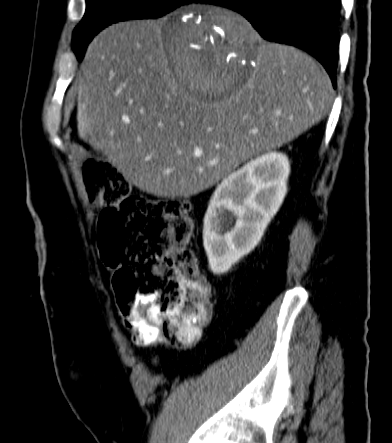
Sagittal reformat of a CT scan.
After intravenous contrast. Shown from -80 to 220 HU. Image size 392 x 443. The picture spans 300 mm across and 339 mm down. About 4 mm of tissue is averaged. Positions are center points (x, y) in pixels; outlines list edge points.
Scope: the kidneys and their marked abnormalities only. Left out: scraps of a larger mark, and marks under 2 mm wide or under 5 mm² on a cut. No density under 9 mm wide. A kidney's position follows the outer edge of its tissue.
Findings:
Right kidney tissue: outline (268, 152) (280, 152) (285, 154) (290, 163) (290, 174) (287, 180) (287, 192) (283, 202) (279, 210) (267, 226) (266, 231) (257, 247) (248, 255) (243, 257) (227, 272) (222, 274) (215, 274) (210, 269) (209, 260) (207, 258) (203, 244) (203, 224) (211, 197) (216, 186) (230, 173) (240, 168) (242, 165) (259, 155).
No focal lesion is recorded in the right kidney on this cut.